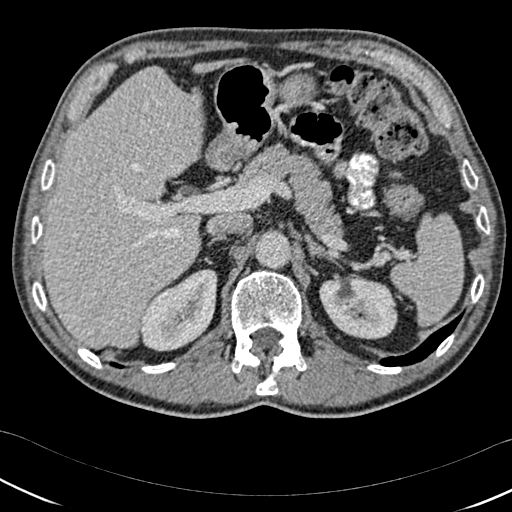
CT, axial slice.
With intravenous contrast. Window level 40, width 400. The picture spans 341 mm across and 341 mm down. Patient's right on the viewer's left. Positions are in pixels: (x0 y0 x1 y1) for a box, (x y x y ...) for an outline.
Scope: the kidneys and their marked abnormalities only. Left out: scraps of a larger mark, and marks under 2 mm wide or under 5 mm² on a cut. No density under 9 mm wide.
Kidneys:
Right kidney tissue: outline (201 270 210 270 217 276 215 311 212 316 212 320 207 325 206 329 197 338 193 339 188 344 177 348 176 350 158 351 147 347 144 344 143 320 150 303 165 290 169 290 170 288 176 287 180 282 184 281 186 278 193 275 194 273 200 272), cut through its upper pole. Left kidney tissue: outline (345 278 359 278 366 281 380 283 389 289 395 303 395 309 397 311 396 325 389 335 376 339 359 338 350 335 349 333 345 333 343 330 339 329 333 323 332 319 327 314 323 303 321 302 320 288 327 281 338 281 342 279 343 281 342 287 339 290 339 294 342 297 351 296 353 292 350 284), cut through its upper pole.
- The left kidney has an abnormality of 11 mm, anteromedial part, at (338 279 354 298); average density -10 HU, near water density.
No focal abnormality is marked in the right kidney on this image.